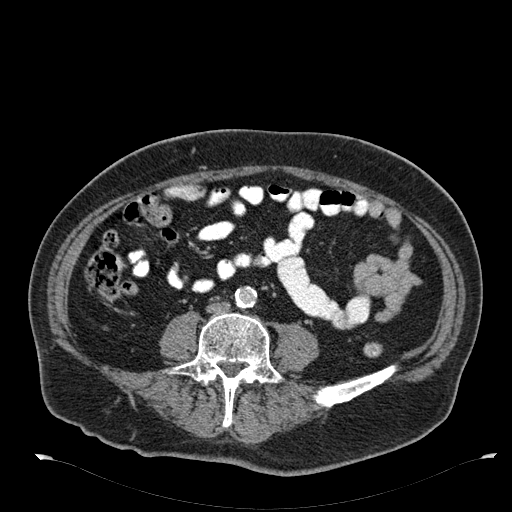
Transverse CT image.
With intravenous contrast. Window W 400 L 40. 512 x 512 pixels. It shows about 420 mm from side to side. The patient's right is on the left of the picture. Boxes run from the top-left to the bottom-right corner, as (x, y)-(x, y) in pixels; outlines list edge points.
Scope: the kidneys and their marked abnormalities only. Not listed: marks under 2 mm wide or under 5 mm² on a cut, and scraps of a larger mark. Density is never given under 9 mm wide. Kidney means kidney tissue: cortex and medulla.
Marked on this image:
No kidney is on this slice, which lies roughly 4 cm below the level of the kidneys.